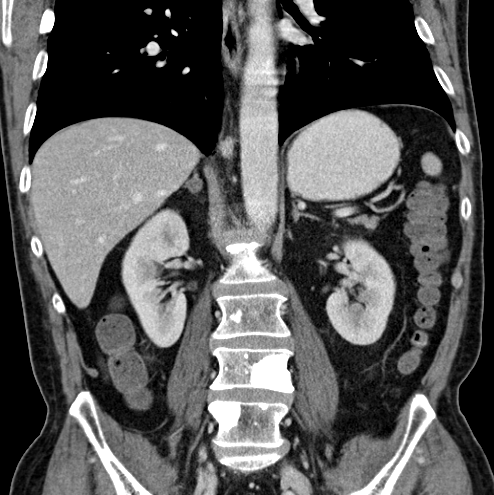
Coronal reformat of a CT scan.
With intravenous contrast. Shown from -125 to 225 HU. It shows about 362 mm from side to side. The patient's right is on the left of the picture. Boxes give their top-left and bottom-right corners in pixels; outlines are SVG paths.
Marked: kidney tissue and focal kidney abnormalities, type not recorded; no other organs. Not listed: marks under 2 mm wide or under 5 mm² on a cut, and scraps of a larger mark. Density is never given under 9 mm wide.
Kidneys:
The right renal parenchyma is at x1=120 y1=208 x2=191 y2=350. The left renal parenchyma is at x1=324 y1=238 x2=397 y2=347.
No abnormality is recorded in either kidney on this cut.